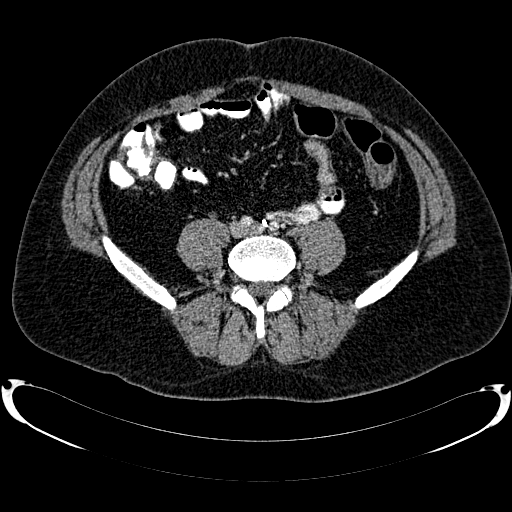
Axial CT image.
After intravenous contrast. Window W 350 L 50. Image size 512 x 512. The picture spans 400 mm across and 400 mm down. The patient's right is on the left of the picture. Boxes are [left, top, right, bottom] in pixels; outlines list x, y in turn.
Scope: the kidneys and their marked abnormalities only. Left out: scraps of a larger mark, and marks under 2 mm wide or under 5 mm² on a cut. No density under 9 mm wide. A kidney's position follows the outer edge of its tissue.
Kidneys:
No kidney is on this slice, which lies about 4 cm below the level of the kidneys.